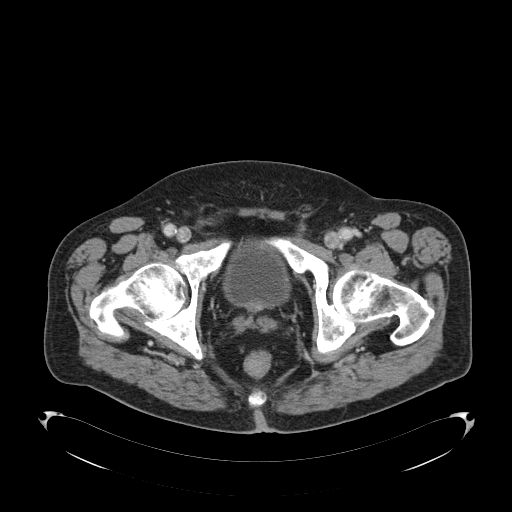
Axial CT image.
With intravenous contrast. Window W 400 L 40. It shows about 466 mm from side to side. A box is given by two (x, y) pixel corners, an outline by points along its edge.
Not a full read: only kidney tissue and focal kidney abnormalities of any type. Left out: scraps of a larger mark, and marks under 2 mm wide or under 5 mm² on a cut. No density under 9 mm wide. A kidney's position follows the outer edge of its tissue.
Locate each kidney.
This slice is about 21 cm below the level of the kidneys and shows no kidney.
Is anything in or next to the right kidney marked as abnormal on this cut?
No.
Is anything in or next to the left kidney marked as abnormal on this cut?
No.